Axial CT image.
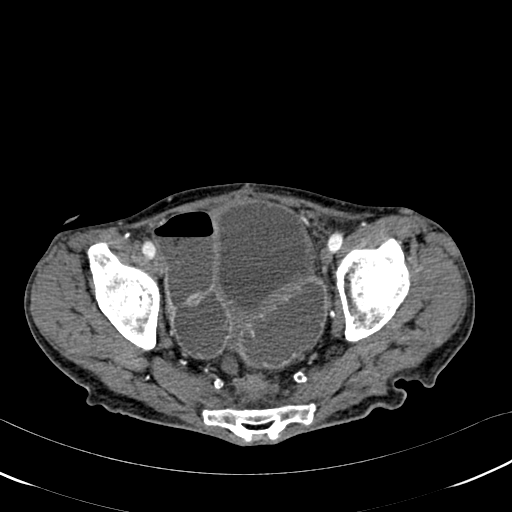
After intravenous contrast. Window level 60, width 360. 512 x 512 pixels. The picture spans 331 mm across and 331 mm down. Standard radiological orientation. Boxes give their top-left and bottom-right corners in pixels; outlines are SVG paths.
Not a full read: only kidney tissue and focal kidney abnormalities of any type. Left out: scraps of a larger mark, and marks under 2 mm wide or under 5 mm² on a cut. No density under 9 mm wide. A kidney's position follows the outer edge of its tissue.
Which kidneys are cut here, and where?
The slice lies below the level of the kidneys, by roughly 16 cm; no kidney tissue is cut.
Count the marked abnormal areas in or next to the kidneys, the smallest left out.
None.